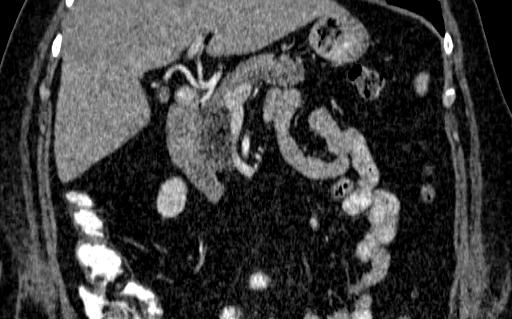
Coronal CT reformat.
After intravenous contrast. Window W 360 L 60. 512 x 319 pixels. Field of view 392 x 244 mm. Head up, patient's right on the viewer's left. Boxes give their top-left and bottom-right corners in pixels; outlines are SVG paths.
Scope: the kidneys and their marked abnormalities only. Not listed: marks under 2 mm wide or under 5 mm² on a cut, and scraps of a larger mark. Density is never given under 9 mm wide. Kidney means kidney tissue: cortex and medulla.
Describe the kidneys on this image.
Right kidney x1=153 y1=174 x2=188 y2=219. No left kidney on this image.
The right kidney shows no marked abnormality here.